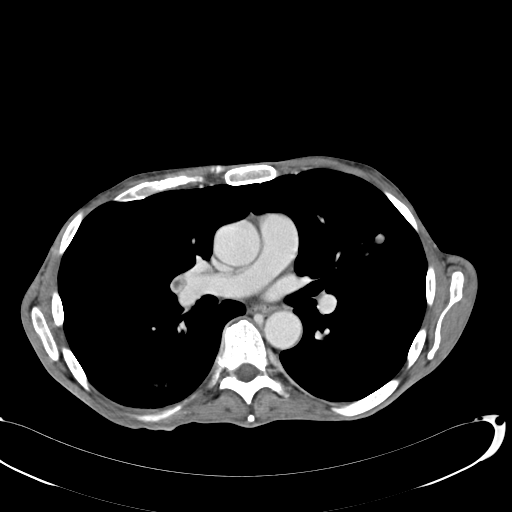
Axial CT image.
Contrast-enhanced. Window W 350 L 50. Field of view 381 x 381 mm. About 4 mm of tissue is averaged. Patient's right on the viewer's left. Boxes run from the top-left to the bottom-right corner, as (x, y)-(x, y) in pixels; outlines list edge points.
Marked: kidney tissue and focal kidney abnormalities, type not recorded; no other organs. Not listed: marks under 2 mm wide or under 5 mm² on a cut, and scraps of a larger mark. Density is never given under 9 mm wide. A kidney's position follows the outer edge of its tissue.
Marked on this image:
This slice is about 19 cm above the level of the kidney and shows no kidney.